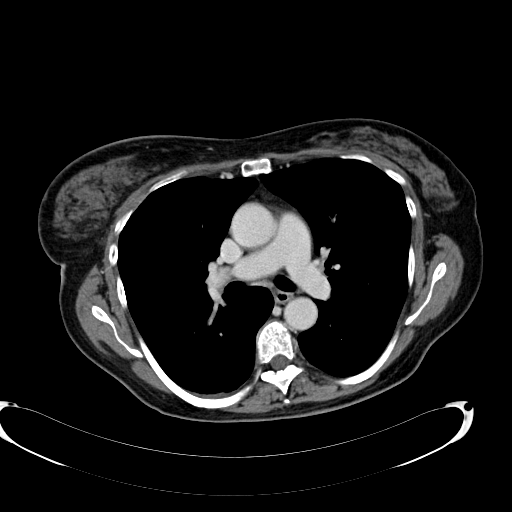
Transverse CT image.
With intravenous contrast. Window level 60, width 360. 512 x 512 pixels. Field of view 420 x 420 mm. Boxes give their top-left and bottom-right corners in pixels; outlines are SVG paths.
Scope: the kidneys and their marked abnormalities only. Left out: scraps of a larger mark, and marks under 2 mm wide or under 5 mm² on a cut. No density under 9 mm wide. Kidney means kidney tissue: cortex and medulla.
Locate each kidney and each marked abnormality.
The slice lies above the level of the kidneys, by about 15 cm; no kidney tissue is cut.